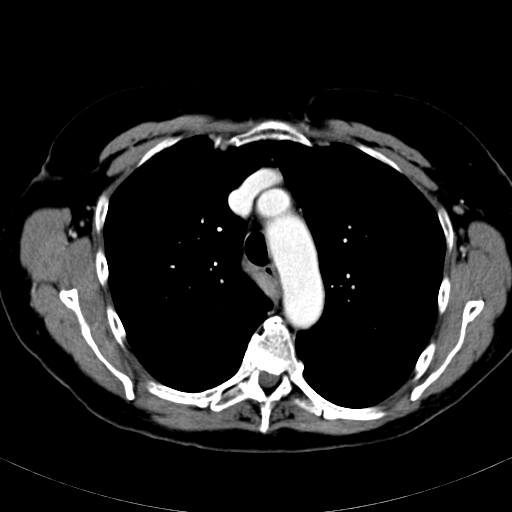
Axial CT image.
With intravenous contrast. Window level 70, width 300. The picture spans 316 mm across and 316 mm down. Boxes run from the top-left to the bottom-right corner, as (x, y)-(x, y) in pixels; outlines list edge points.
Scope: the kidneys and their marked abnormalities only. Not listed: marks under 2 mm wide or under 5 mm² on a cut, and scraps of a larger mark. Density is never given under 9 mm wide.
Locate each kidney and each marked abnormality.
No kidney is on this slice, which lies about 12 cm above the level of the kidneys.